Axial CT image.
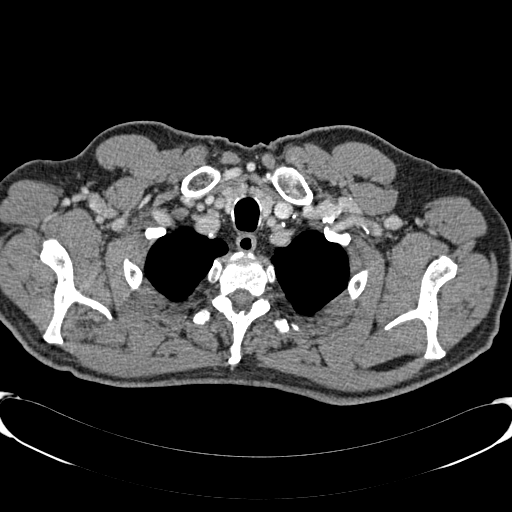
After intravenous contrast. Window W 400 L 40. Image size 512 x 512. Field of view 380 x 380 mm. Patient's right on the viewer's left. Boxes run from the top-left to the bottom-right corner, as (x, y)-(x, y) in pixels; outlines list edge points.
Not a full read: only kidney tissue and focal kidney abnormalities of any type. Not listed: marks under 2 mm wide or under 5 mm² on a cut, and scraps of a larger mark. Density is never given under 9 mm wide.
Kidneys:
This slice is roughly 26 cm above the level of the kidneys and shows no kidney.